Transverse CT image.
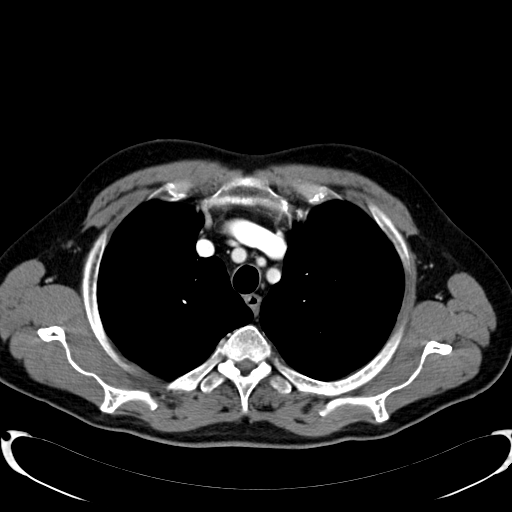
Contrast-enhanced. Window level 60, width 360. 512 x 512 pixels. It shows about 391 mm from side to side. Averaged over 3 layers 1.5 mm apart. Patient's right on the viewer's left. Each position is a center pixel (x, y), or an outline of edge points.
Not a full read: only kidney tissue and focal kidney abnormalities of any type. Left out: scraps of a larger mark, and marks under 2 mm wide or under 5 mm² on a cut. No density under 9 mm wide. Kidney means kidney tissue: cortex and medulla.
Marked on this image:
This slice is about 26 cm above the level of the kidney and shows no kidney.